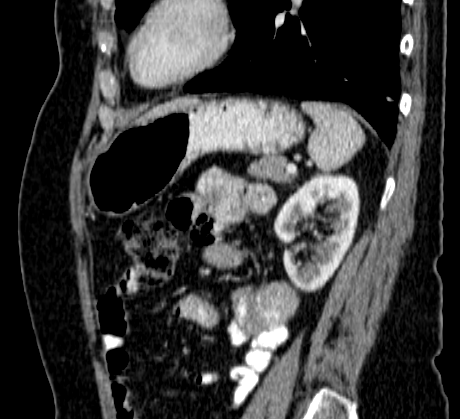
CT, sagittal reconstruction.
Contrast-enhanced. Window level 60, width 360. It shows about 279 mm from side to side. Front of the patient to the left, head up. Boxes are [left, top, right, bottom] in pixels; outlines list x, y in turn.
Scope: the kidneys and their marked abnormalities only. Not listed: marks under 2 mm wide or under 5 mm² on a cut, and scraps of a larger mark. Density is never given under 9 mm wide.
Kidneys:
The left renal parenchyma is at [272, 174, 362, 294].
No focal lesion is recorded in the left kidney on this cut.